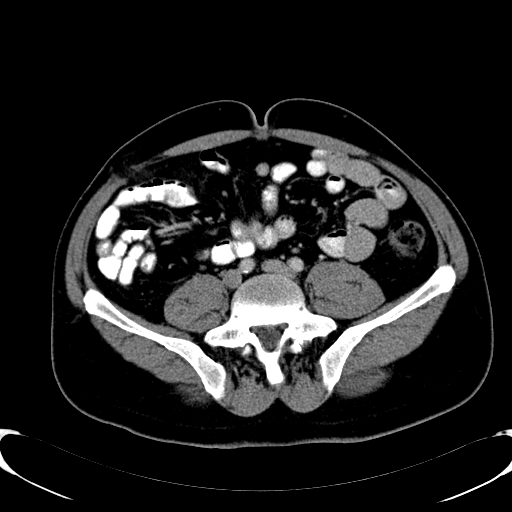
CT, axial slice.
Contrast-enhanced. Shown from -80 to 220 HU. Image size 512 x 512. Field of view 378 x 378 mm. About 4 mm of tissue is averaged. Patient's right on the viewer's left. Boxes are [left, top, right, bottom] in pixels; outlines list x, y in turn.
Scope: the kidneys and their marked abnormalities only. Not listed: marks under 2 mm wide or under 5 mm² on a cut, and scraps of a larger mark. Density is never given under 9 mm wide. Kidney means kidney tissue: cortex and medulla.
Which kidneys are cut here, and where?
The slice lies below the level of the kidney, by less than 3 cm; no kidney tissue is cut.
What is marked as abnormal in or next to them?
None.